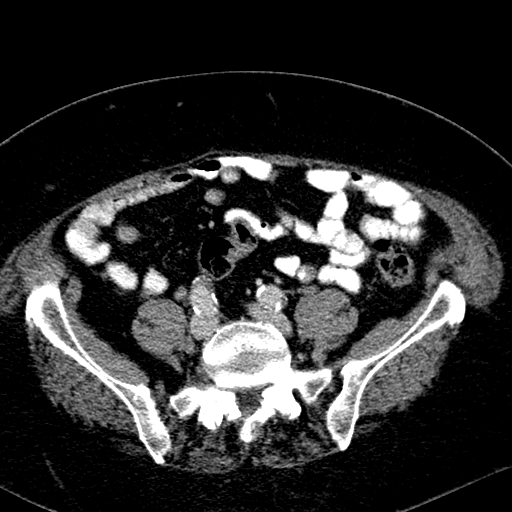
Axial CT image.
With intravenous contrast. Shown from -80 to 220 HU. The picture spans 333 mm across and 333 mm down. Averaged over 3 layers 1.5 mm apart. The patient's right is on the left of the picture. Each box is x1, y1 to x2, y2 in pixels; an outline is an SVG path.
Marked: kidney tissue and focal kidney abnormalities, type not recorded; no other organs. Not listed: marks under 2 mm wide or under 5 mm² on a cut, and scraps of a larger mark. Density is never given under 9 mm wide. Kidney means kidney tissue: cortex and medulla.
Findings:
No kidney is on this slice, which lies about 5 cm below the level of the kidneys.